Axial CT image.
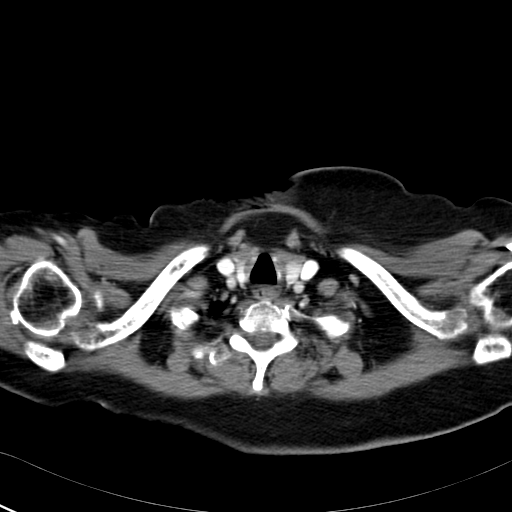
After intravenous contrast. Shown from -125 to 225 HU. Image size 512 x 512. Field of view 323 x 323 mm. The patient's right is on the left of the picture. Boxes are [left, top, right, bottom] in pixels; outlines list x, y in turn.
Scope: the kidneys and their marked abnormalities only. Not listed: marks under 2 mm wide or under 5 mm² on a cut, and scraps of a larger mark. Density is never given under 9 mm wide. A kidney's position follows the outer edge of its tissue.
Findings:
This slice is about 26 cm above the level of the kidneys and shows no kidney.